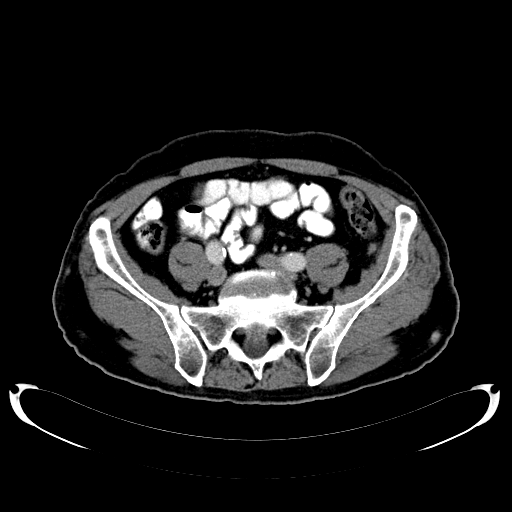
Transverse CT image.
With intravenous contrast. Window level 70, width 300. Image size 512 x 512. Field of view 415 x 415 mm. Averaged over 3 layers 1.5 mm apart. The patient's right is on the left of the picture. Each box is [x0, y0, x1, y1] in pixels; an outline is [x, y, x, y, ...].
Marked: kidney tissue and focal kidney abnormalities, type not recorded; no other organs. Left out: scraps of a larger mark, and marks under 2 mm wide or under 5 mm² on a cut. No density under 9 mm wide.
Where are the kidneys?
The slice lies below the level of the kidneys, by roughly 8 cm; no kidney tissue is cut.
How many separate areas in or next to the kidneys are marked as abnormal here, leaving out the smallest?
None.